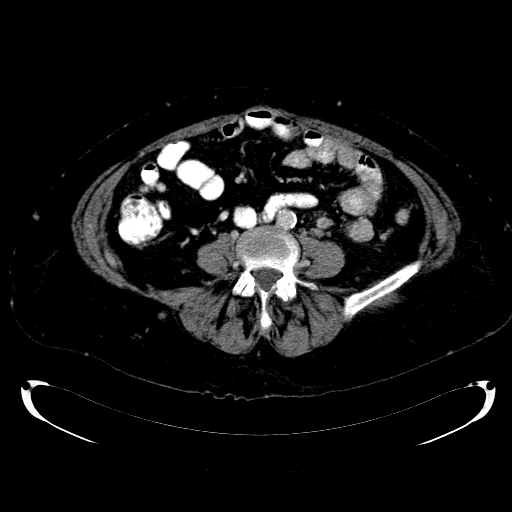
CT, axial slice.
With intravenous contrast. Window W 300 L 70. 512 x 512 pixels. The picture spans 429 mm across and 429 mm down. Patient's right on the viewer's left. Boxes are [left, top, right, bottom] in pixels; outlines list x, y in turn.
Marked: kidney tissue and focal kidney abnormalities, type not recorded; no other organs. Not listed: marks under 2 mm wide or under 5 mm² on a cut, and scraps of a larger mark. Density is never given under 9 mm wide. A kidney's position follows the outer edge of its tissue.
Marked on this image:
No kidney is on this slice, which lies roughly 3 cm below the level of the kidney.